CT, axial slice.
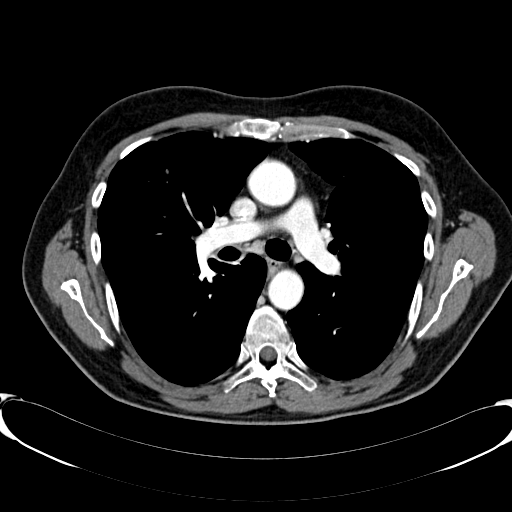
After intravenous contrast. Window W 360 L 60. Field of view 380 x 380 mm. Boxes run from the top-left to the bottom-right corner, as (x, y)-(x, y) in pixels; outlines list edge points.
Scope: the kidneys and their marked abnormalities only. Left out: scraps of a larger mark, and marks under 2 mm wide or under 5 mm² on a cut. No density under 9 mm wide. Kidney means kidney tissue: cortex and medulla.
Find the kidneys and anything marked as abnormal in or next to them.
No kidney is on this slice, which lies roughly 20 cm above the level of the kidneys.